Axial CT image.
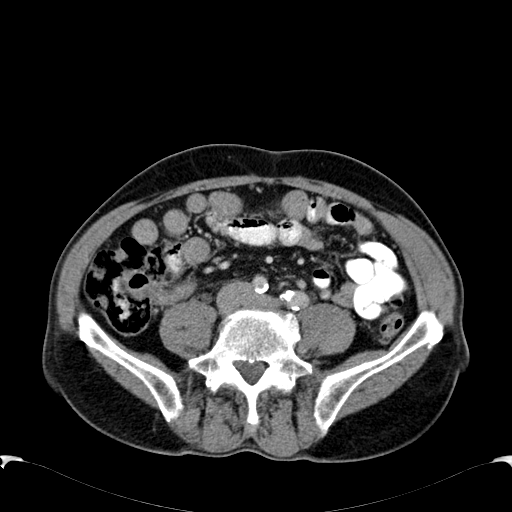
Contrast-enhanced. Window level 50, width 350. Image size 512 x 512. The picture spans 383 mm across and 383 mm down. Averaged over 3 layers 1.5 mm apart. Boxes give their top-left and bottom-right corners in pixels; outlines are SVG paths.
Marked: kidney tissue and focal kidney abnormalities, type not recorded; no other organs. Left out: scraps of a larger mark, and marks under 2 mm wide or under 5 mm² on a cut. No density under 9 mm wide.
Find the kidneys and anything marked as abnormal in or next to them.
This slice is about 4 cm below the level of the kidneys and shows no kidney.